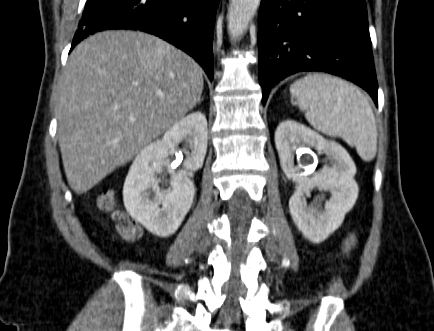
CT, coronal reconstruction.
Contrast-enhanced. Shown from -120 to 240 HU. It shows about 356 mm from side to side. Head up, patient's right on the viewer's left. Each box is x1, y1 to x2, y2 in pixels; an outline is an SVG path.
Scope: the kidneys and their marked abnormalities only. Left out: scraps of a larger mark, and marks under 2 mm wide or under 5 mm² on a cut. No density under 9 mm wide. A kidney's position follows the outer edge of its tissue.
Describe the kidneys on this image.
The right renal parenchyma is at x1=121 y1=110 x2=209 y2=240. Left kidney tissue: x1=273 y1=119 x2=361 y2=245.
No lesion is recorded in either kidney on this cut.